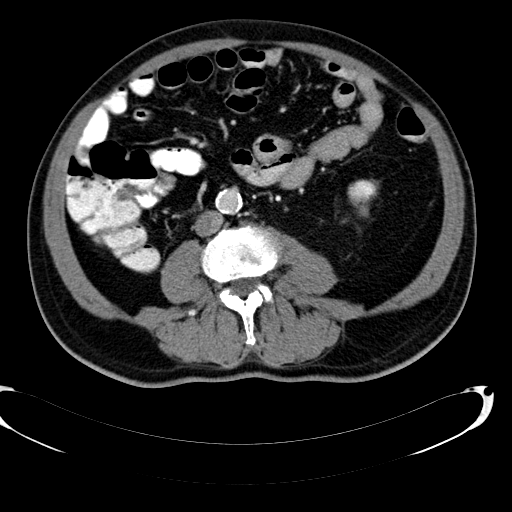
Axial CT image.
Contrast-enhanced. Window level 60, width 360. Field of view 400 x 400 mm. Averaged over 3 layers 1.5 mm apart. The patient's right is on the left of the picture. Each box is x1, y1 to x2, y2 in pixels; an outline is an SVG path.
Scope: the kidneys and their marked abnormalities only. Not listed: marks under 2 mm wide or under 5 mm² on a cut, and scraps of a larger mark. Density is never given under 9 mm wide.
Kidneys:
No right kidney on this image. Left kidney x1=347 y1=178 x2=378 y2=216, at the level of its lower third.
No focal abnormality is marked in the left kidney on this image.